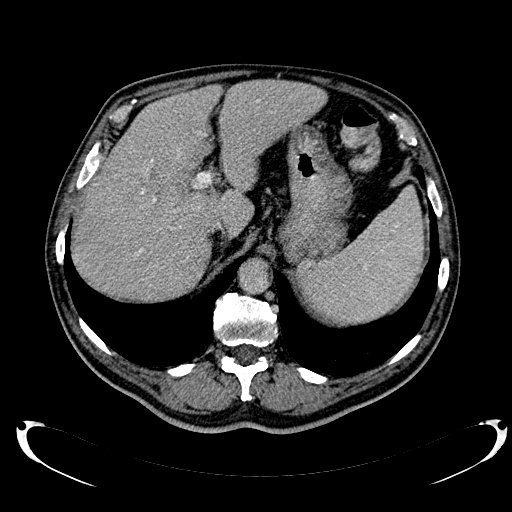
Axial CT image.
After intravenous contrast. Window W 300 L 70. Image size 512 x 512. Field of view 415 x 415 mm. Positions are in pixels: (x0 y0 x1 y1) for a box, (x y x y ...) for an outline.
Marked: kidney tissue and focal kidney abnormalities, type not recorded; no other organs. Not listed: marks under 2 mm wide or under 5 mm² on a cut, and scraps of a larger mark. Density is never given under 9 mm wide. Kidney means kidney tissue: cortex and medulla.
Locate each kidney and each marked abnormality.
This slice is roughly 4 cm above the level of the kidneys and shows no kidney.